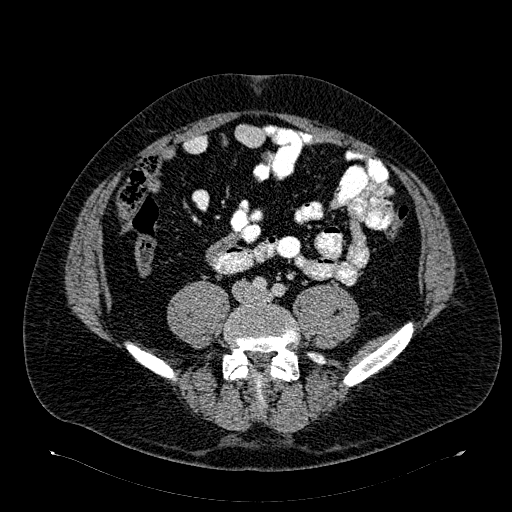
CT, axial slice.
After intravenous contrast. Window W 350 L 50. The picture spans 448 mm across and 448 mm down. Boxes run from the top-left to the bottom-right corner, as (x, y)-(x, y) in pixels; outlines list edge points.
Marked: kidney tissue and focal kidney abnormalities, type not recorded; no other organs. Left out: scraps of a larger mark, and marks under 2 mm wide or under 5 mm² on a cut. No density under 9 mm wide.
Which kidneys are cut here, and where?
No kidney is on this slice, which lies about 5 cm below the level of the kidneys.
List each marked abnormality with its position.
None.